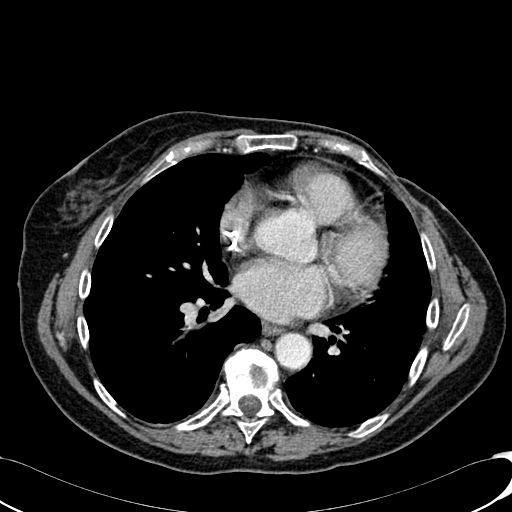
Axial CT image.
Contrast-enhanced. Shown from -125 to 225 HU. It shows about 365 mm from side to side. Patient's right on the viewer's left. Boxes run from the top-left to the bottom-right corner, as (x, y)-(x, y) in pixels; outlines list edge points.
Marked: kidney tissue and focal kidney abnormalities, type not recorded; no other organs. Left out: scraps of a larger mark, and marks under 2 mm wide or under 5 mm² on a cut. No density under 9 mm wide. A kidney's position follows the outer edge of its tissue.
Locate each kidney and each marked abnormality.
The slice lies above the level of the kidneys, by roughly 9 cm; no kidney tissue is cut.